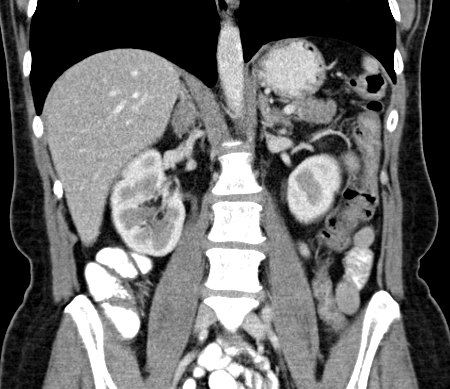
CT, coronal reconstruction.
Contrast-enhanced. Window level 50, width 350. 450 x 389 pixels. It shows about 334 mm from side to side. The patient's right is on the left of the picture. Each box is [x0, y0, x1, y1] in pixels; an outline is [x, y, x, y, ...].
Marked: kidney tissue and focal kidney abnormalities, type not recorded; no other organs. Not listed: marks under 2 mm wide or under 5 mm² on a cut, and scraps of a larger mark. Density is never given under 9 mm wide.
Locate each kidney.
Right kidney tissue: outline [150, 150, 156, 150, 161, 156, 161, 173, 163, 176, 164, 185, 162, 188, 156, 190, 146, 201, 145, 209, 148, 220, 148, 221, 152, 215, 158, 217, 162, 213, 165, 207, 165, 195, 171, 192, 179, 194, 184, 204, 185, 211, 185, 217, 178, 241, 170, 252, 162, 256, 139, 253, 131, 249, 127, 245, 123, 238, 116, 231, 116, 224, 111, 201, 115, 184, 121, 178, 124, 171, 133, 161]. Left kidney tissue: outline [321, 156, 329, 158, 335, 163, 337, 173, 339, 175, 339, 185, 334, 191, 331, 200, 331, 205, 325, 213, 315, 219, 301, 219, 294, 214, 289, 202, 289, 178, 299, 165, 305, 160, 312, 157].
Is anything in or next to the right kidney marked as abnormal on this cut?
No. No focal abnormality is recorded in the right kidney on this cut.
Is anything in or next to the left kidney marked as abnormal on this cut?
No. No focal abnormality is marked in the left kidney on this image.